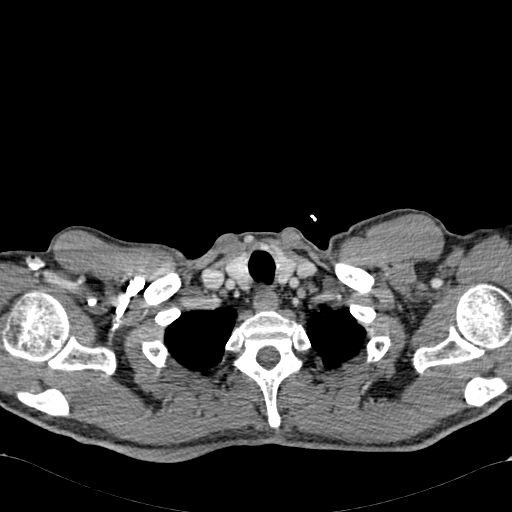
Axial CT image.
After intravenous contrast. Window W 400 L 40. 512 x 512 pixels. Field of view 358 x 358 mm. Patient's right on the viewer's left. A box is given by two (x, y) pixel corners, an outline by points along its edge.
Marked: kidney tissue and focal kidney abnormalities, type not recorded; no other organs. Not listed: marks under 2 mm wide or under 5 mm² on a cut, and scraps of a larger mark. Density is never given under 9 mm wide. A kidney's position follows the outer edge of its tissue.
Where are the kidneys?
This slice is about 27 cm above the level of the kidney and shows no kidney.
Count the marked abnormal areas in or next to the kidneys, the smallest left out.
None.